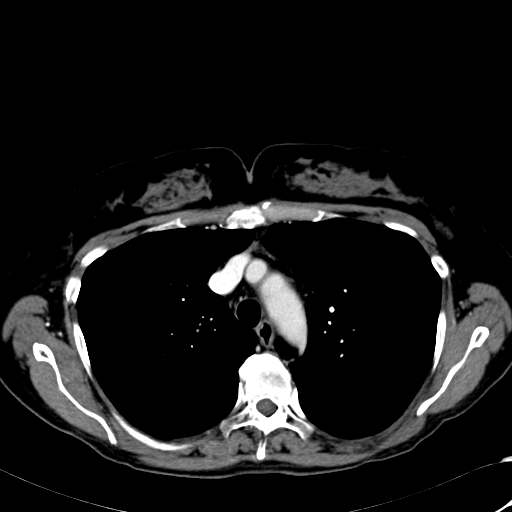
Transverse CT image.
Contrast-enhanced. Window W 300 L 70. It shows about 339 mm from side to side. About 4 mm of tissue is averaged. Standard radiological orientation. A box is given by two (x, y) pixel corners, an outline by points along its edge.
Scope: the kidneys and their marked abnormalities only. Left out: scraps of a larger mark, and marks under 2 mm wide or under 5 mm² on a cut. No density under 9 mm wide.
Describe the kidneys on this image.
The slice lies above the level of the kidney, by about 19 cm; no kidney tissue is cut.